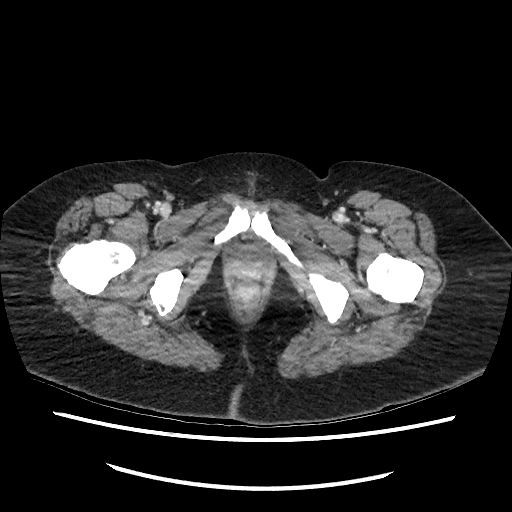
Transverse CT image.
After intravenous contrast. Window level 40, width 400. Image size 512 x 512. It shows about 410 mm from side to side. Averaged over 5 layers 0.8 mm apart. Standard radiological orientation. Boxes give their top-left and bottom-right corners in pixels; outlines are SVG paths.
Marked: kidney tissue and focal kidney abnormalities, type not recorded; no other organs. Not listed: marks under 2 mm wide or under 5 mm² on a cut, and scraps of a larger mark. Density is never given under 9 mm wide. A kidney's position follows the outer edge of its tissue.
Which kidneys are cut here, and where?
The slice lies below the level of the kidneys, by about 17 cm; no kidney tissue is cut.
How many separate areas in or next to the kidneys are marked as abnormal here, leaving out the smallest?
None.